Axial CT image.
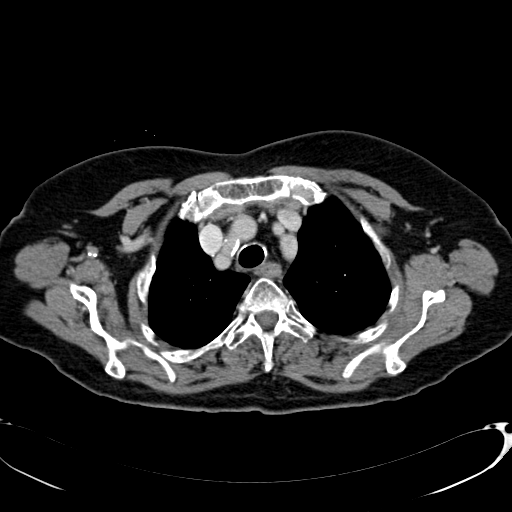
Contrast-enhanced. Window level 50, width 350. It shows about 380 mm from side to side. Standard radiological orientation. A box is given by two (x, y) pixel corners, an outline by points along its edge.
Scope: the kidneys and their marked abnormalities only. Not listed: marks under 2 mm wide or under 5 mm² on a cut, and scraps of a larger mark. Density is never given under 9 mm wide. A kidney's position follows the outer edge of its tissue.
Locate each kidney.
This slice is roughly 22 cm above the level of the kidneys and shows no kidney.
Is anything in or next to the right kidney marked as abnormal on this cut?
No.
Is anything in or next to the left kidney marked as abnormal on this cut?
No.